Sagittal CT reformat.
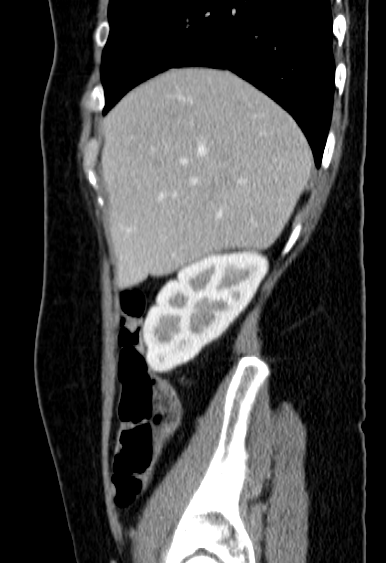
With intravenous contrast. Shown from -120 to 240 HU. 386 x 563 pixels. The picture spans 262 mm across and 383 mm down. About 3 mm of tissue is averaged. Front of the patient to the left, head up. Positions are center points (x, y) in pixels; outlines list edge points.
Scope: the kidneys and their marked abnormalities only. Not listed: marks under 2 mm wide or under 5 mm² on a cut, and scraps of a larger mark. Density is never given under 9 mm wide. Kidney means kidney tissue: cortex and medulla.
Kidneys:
Right kidney tissue: outline (225, 252) (254, 252) (263, 255) (266, 258) (268, 264) (268, 272) (266, 276) (258, 286) (250, 302) (240, 315) (217, 338) (203, 347) (193, 359) (170, 371) (155, 372) (150, 368) (147, 358) (147, 347) (144, 339) (144, 326) (149, 310) (157, 302) (159, 291) (165, 283) (174, 279) (181, 269) (201, 259).
No focal lesion is recorded in the right kidney on this cut.